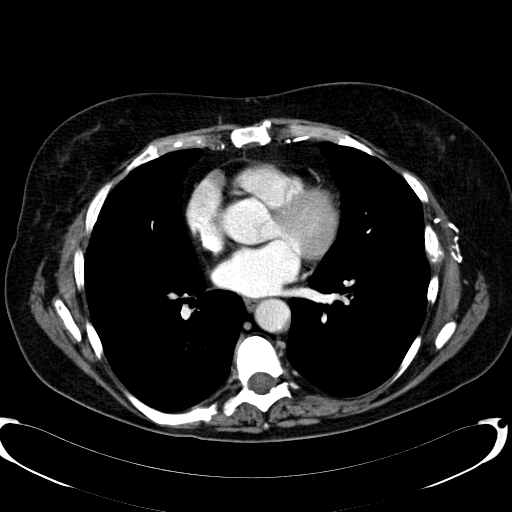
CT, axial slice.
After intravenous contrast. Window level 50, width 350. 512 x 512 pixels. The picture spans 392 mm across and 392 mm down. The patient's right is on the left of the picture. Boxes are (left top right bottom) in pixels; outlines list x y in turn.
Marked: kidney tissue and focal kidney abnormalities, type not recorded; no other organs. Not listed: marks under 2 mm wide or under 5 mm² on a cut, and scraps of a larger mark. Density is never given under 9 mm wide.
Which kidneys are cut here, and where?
This slice is about 13 cm above the level of the kidneys and shows no kidney.
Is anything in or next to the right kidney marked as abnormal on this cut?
No.
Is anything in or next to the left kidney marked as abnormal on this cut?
No.